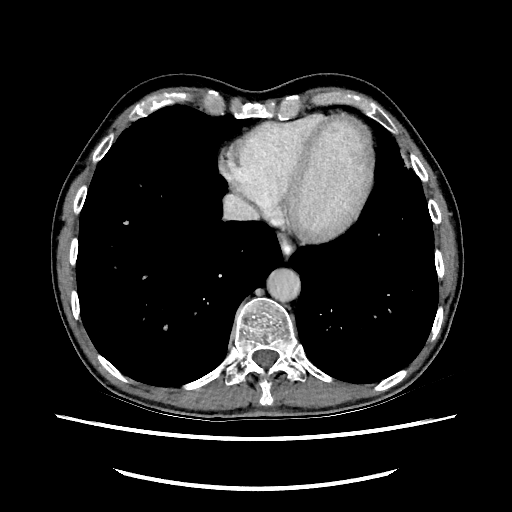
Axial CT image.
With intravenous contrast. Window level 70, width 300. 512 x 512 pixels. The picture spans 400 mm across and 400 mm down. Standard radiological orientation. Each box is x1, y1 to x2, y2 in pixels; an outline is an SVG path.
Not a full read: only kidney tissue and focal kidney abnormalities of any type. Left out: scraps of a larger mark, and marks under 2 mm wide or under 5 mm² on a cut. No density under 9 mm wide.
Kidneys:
The slice lies above the level of the kidneys, by roughly 4 cm; no kidney tissue is cut.